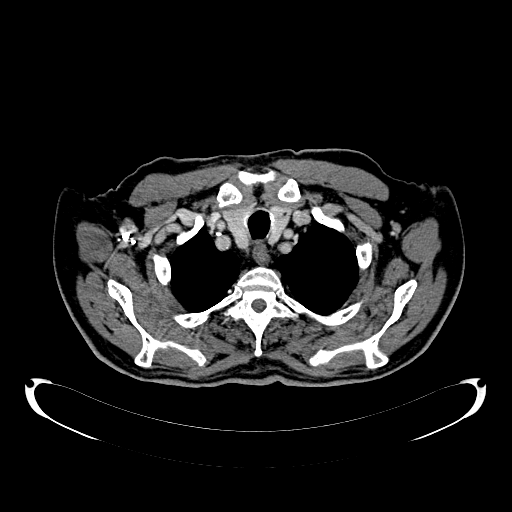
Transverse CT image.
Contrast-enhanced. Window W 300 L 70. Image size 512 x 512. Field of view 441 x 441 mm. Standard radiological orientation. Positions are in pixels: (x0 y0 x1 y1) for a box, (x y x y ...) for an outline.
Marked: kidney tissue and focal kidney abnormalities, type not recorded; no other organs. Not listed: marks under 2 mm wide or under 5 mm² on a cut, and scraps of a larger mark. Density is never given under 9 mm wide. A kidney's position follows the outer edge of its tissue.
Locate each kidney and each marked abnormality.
No kidney is on this slice, which lies about 25 cm above the level of the kidneys.